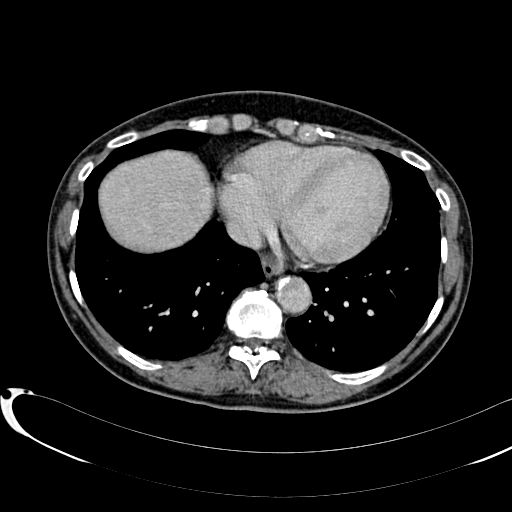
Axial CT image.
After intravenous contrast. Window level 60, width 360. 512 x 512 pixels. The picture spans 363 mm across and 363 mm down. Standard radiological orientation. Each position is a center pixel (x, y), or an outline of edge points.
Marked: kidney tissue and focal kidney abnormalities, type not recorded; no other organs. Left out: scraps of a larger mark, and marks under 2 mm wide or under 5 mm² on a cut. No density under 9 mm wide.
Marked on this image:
The slice lies above the level of the kidneys, by roughly 7 cm; no kidney tissue is cut.